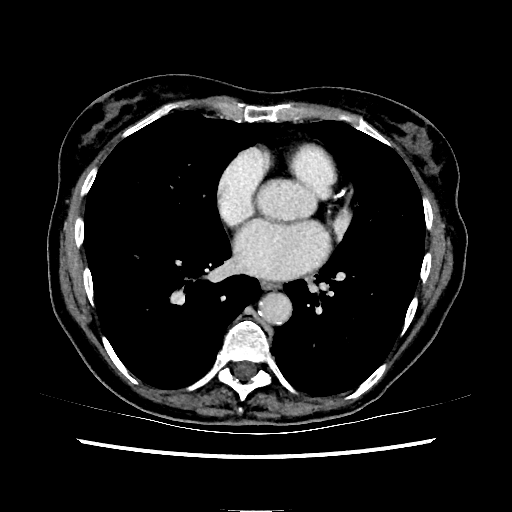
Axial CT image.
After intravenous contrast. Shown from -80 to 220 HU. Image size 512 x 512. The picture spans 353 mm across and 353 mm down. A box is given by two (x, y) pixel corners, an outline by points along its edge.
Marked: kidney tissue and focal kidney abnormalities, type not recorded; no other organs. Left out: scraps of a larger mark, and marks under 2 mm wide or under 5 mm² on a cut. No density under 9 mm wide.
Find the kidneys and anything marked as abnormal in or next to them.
This slice is roughly 10 cm above the level of the kidneys and shows no kidney.